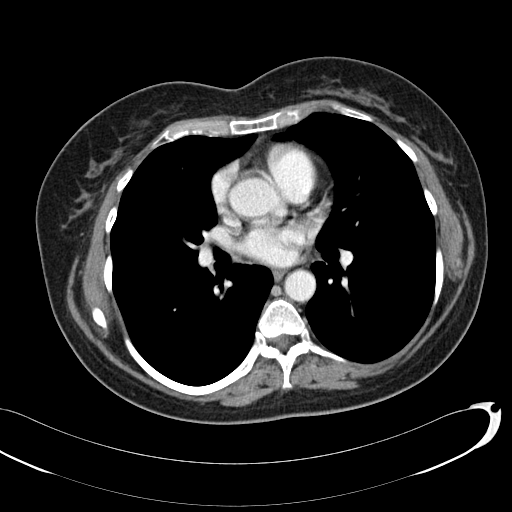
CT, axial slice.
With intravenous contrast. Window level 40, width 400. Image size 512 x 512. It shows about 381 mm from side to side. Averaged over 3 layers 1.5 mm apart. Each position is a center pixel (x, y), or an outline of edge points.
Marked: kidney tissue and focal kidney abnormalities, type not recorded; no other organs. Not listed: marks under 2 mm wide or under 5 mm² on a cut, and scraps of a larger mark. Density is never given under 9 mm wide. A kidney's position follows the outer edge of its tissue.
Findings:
This slice is roughly 14 cm above the level of the kidneys and shows no kidney.